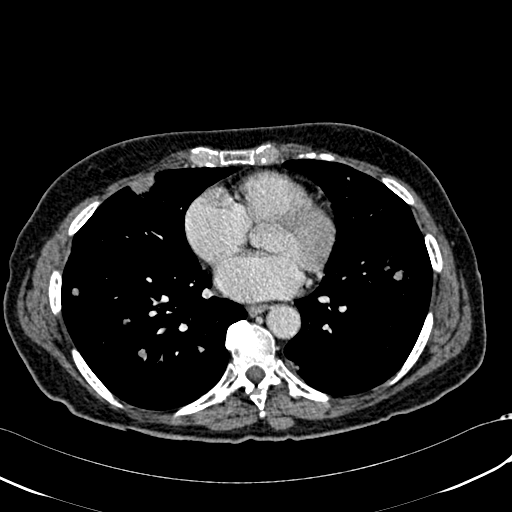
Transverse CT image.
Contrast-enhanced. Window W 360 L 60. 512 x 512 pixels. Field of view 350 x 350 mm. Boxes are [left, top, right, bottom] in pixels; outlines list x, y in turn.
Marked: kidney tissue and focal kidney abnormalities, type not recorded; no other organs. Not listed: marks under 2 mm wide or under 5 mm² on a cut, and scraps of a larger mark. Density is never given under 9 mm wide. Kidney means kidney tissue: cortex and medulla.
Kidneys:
No kidney is on this slice, which lies roughly 11 cm above the level of the kidneys.